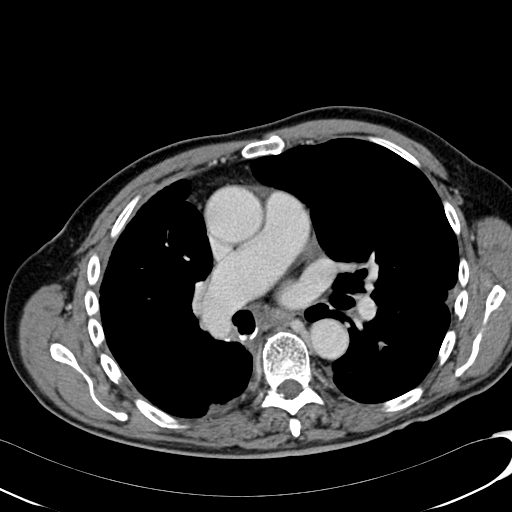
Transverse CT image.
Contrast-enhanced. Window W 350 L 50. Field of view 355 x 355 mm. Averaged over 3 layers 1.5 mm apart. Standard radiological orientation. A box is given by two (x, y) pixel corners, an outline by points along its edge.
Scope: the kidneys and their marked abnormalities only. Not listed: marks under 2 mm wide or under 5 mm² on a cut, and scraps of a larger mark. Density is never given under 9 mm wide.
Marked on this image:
This slice is roughly 13 cm above the level of the kidneys and shows no kidney.